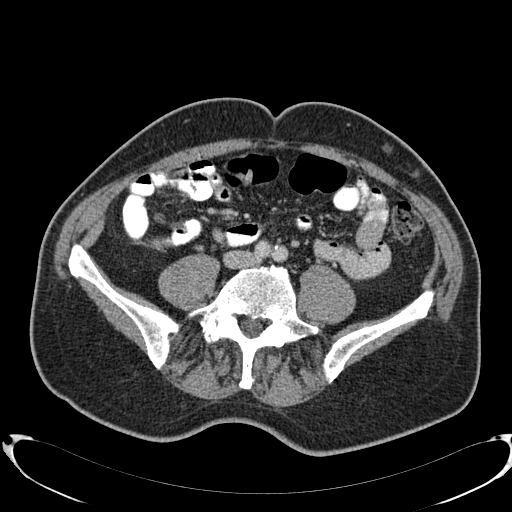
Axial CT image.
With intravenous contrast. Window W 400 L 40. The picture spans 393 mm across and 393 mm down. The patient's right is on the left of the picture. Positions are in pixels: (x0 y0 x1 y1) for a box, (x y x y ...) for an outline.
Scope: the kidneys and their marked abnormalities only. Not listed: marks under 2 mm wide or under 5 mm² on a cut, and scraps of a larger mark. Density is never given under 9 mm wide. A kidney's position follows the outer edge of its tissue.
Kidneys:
This slice is roughly 3 cm below the level of the kidneys and shows no kidney.